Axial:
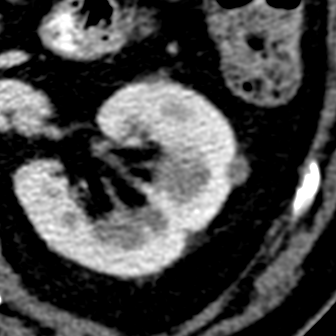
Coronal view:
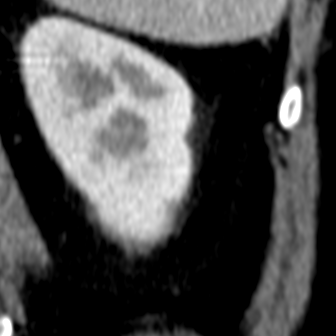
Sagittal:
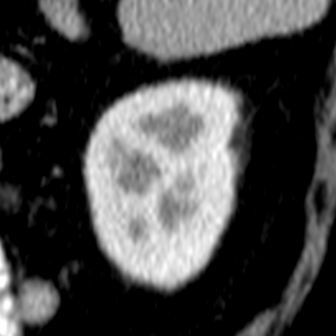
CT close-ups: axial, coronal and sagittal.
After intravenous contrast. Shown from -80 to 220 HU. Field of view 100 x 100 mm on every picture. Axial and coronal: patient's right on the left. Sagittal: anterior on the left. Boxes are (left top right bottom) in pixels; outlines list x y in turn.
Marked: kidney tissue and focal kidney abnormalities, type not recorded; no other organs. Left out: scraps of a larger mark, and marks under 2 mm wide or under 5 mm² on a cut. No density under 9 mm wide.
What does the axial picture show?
Left kidney tissue: outline (153 73 161 73 167 76 171 83 187 86 190 91 204 96 225 117 231 129 231 135 236 138 236 153 238 154 226 166 226 173 235 186 228 192 225 205 221 207 215 218 209 221 204 228 192 228 183 232 182 258 169 264 167 268 156 274 146 274 143 279 130 279 127 274 110 274 107 271 94 271 87 264 63 258 62 254 54 251 38 235 37 229 30 225 25 207 20 204 17 196 15 175 20 165 33 162 36 157 44 157 47 162 57 162 60 165 63 175 70 180 71 186 78 191 83 208 93 218 107 218 119 208 141 207 144 204 142 185 145 185 147 180 154 176 157 146 150 142 130 144 128 142 114 141 112 137 101 131 99 114 101 112 101 104 107 101 114 91 119 91 122 86 135 83 140 78).
Lesion of the left kidney, posterolateral part, 10 x 7 mm, outline (191 228 204 228 210 234 210 240 197 251 194 251 189 256 184 256 183 255 184 252 182 249 182 233 183 231 189 230). 8 x 8 mm lesion of the left kidney, lateral part, outline (234 157 243 157 251 165 251 176 249 178 248 182 231 182 230 178 226 174 226 165).
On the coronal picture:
Left kidney tissue: outline (54 17 62 18 68 22 85 23 98 32 111 33 126 42 135 43 144 52 153 54 159 62 167 64 180 74 192 92 195 121 183 135 183 141 192 151 192 188 183 202 172 228 163 239 155 240 150 244 134 244 119 238 105 229 50 152 28 100 20 62 20 48 27 33 37 22 44 18).
9 x 7 mm lesion of the left kidney, lateral part, outline (194 123 206 124 210 130 210 134 207 141 201 145 200 147 189 148 183 142 183 134 185 130 191 124).
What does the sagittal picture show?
Left kidney tissue: outline (174 82 217 84 228 88 238 97 242 110 241 121 232 129 227 139 228 144 238 154 238 189 227 228 218 242 217 249 205 266 194 277 176 289 152 289 135 284 124 277 104 253 93 226 84 174 85 150 98 120 117 100 138 88).
9 x 7 mm lesion of the left kidney, posterior part, outline (239 123 245 123 250 126 251 138 249 142 249 146 247 148 231 148 229 147 226 140 234 125).
Axial (180 226 212 258), coronal (181 121 212 150) and sagittal (224 121 253 150) show the same lesion: left kidney, posterolateral part, at the junction of the mid portion and upper pole, 8 x 8 x 7 mm (transverse x AP x craniocaudal).